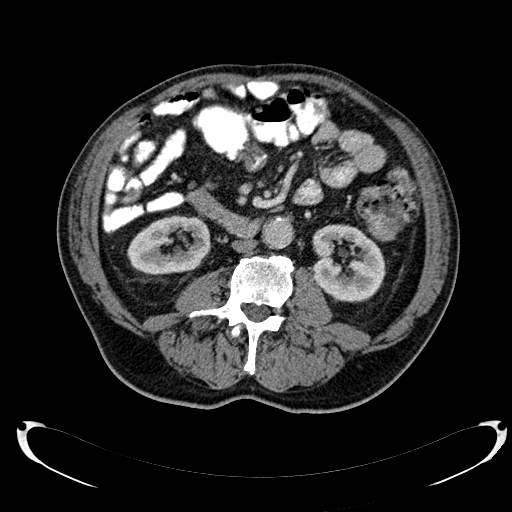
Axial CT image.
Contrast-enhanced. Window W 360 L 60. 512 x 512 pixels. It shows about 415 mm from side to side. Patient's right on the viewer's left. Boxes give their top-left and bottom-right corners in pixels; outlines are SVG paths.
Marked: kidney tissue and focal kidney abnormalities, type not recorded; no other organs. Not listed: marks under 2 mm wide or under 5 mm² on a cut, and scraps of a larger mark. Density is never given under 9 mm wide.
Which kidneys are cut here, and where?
The right renal parenchyma is at x1=125 y1=214 x2=212 y2=277. Left kidney tissue: x1=311 y1=223 x2=387 y2=304.
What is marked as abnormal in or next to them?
No focal abnormality is marked in either kidney on this image.